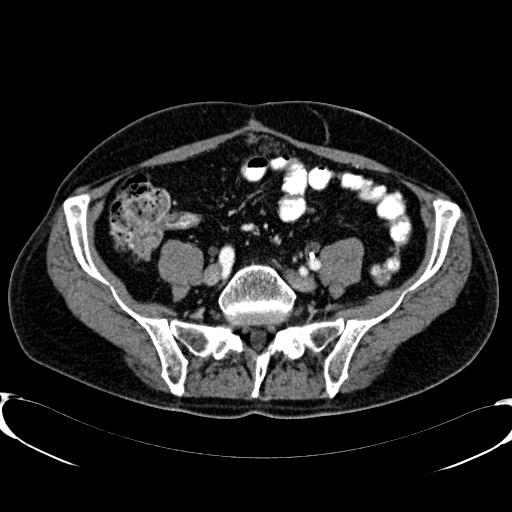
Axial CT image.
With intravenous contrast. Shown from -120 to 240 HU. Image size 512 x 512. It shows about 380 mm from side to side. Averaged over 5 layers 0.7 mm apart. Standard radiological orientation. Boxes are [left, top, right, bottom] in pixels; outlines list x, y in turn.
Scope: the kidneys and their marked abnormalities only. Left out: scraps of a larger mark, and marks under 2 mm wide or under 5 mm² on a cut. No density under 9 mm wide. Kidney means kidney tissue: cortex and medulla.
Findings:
The slice lies below the level of the kidneys, by about 8 cm; no kidney tissue is cut.